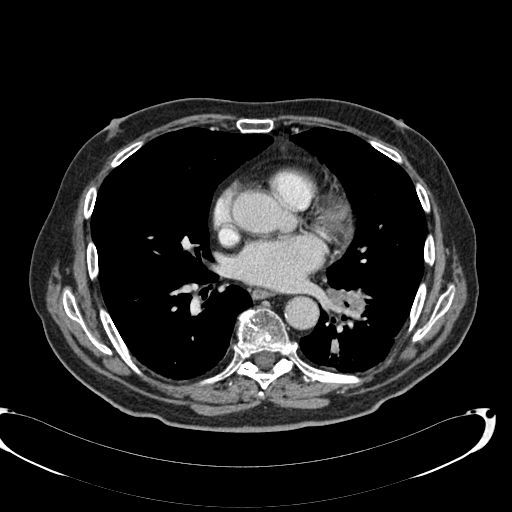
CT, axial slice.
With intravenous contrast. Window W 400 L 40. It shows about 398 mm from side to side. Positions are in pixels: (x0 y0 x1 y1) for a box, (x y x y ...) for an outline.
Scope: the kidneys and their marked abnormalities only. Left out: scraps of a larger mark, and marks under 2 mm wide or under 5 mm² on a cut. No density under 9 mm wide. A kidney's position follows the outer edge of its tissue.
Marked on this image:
This slice is roughly 12 cm above the level of the kidneys and shows no kidney.